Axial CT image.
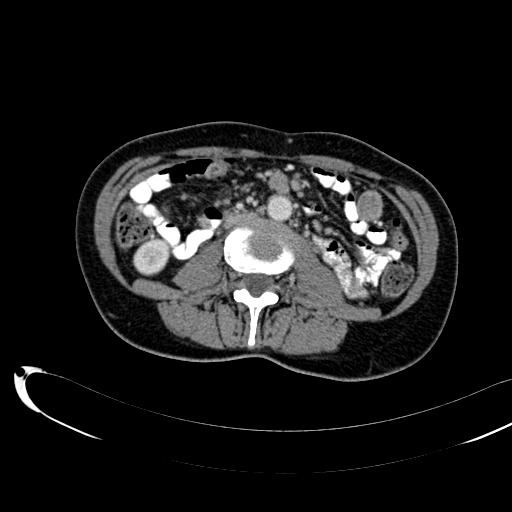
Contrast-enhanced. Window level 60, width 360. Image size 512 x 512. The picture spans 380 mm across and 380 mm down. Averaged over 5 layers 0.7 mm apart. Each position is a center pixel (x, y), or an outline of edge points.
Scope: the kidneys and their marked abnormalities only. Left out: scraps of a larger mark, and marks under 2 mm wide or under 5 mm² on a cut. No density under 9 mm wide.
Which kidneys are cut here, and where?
Right kidney tissue: outline (154, 238) (158, 238) (166, 245) (168, 251) (167, 263) (164, 266) (162, 271) (159, 272) (158, 274) (155, 275) (140, 274) (137, 271) (135, 264) (133, 263) (133, 259) (135, 258) (137, 249) (141, 245) (147, 243) (148, 241) (153, 240); the slice crosses its lower pole. The left kidney is not seen on this cut.
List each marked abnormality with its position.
The right kidney shows no marked lesion here.